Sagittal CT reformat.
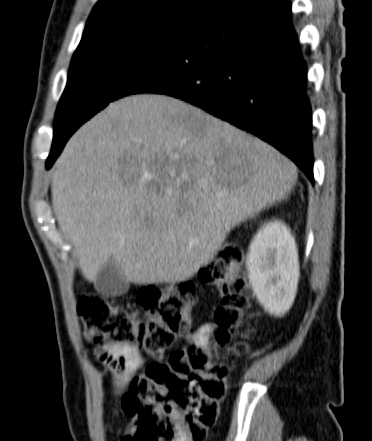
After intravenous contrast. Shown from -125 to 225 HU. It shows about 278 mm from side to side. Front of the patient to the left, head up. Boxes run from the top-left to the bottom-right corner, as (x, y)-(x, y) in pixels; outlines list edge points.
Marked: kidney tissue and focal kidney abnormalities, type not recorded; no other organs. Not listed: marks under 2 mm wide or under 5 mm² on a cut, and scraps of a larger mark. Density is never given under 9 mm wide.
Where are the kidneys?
The right renal parenchyma is at (245, 219)-(301, 318).
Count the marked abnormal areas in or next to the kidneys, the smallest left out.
None.
No lesion is recorded in the right kidney on this cut.